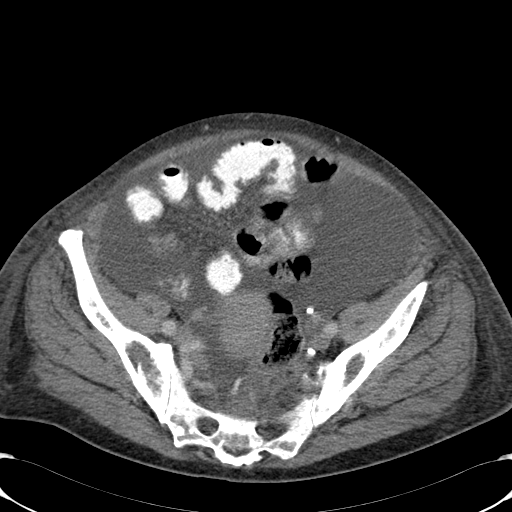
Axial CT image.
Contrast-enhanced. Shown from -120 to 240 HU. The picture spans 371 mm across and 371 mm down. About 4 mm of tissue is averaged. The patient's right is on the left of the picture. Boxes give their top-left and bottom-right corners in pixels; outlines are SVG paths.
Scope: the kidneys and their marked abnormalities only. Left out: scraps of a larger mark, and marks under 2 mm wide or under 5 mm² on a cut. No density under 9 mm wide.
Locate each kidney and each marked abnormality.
This slice is roughly 9 cm below the level of the kidneys and shows no kidney.